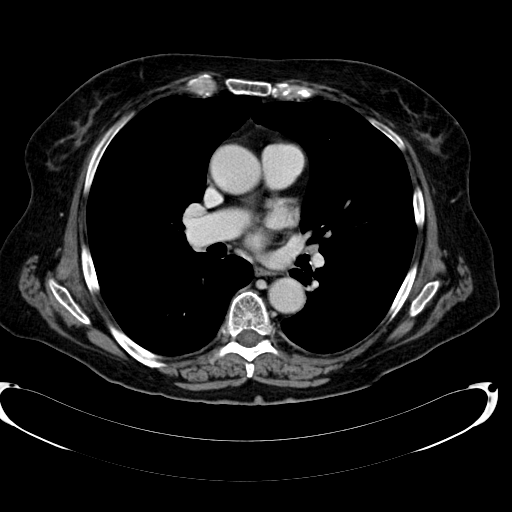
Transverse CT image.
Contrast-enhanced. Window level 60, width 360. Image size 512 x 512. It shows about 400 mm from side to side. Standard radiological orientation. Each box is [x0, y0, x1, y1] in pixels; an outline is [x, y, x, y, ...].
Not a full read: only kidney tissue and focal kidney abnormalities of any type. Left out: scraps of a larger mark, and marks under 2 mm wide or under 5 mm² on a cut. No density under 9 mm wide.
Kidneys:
No kidney is on this slice, which lies roughly 15 cm above the level of the kidneys.